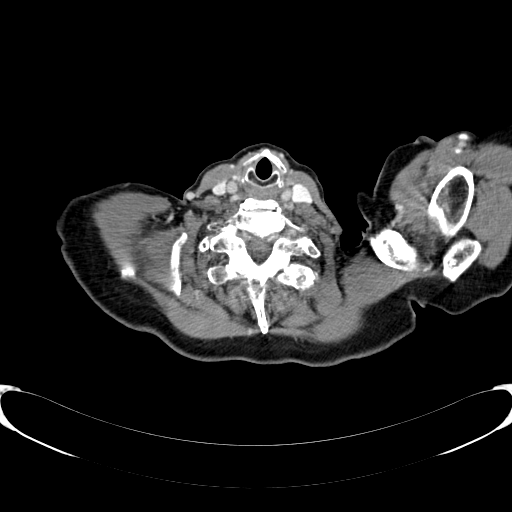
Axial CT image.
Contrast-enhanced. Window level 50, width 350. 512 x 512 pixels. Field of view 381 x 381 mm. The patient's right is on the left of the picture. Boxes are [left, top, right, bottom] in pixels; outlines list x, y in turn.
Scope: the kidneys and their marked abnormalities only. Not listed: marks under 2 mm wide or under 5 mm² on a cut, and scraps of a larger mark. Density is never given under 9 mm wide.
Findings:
No kidney is on this slice, which lies about 21 cm above the level of the kidneys.